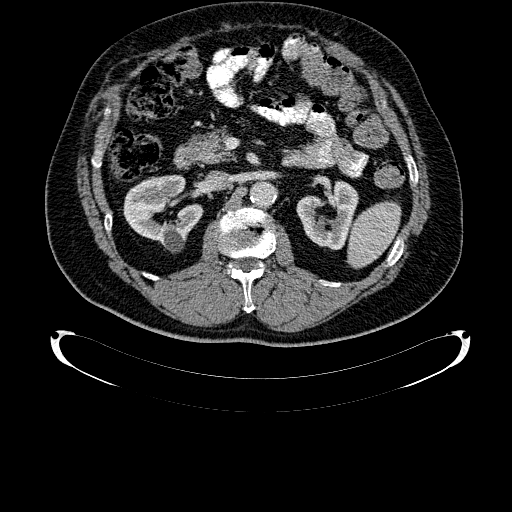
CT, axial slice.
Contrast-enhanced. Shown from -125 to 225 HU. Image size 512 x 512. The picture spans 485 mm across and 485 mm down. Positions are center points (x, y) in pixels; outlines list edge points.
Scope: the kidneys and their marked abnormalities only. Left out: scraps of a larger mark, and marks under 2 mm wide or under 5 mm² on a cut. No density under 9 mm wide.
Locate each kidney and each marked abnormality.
Right kidney tissue: in two parts, outline (171, 175) (182, 176) (186, 182) (185, 189) (181, 193) (170, 197) (166, 203) (157, 204) (152, 208) (152, 210) (154, 211) (152, 215) (152, 219) (161, 226) (162, 226) (166, 223) (167, 225) (163, 229) (165, 230) (162, 236) (164, 238) (163, 243) (156, 240) (146, 238) (145, 236) (141, 235) (132, 228) (126, 219) (124, 213) (124, 203) (126, 201) (126, 196) (129, 191) (140, 183) (154, 177) and outline (194, 204) (202, 206) (203, 215) (200, 221) (189, 232) (187, 235) (187, 239) (184, 240) (172, 225) (175, 225) (179, 221) (178, 219) (179, 212) (186, 207), cut through its mid portion. Left kidney tissue: outline (337, 182) (344, 182) (352, 186) (358, 194) (358, 203) (354, 215) (348, 224) (348, 233) (344, 245) (340, 249) (333, 250) (325, 246) (320, 246) (312, 242) (308, 238) (300, 217) (298, 215) (297, 205) (301, 198) (305, 196) (312, 195) (319, 197) (323, 205) (316, 210) (318, 216) (315, 220) (317, 222) (323, 220) (324, 228) (326, 230) (329, 230) (331, 228) (330, 222) (335, 220) (338, 215) (337, 210) (334, 207) (333, 202) (334, 188).
| Finding and side | Description | Size on this cut | Attenuation | Position |
|---|---|---|---|---|
| lesion, right kidney | posterior part | 2.9 x 2.0 cm | about 15 HU inside, darker than the nearby kidney tissue (about 105 HU) | center (173, 240) |
No focal abnormality is marked in the left kidney on this image.